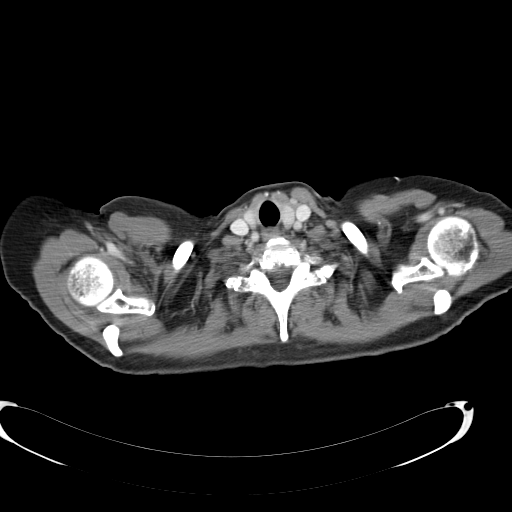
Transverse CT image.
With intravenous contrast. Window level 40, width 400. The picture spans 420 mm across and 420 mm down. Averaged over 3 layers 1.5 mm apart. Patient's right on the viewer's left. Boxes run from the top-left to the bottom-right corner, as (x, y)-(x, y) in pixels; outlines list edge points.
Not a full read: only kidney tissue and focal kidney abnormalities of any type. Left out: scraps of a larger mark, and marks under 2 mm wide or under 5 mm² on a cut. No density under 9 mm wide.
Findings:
This slice is about 25 cm above the level of the kidneys and shows no kidney.